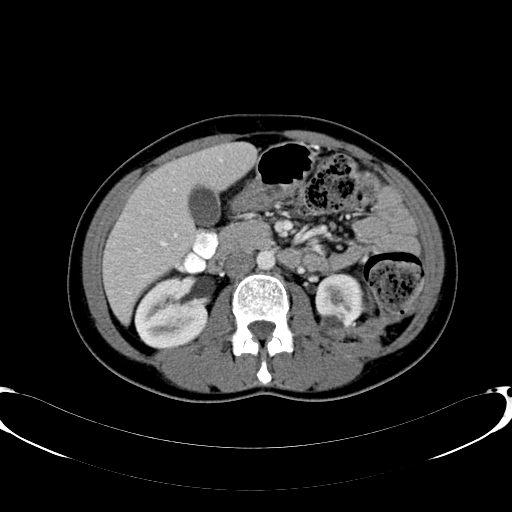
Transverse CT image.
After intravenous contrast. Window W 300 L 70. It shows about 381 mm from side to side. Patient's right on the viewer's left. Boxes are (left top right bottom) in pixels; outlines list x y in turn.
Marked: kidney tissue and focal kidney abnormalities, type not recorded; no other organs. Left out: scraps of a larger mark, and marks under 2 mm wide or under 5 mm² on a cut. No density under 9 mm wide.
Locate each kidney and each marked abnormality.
Right kidney tissue: (133 278 209 349); the slice crosses its interpolar region. Left kidney tissue: outline (336 275 351 276 354 278 361 290 362 306 359 316 354 321 353 326 344 326 343 322 338 317 335 316 321 316 316 306 316 296 319 290 320 283 321 284 324 280).
Abnormality of the left kidney, posterior part, 4.8 x 2.2 cm, outline (323 315 331 315 339 317 343 321 345 326 359 327 362 326 363 323 370 320 379 320 385 325 379 340 373 342 363 340 365 338 362 336 355 335 354 333 356 331 355 331 343 331 335 337 330 335 324 336 320 331 320 322); about 45 HU inside, darker than the nearby kidney tissue (about 145 HU). Abnormality of the left kidney, 1.9 x 0.8 cm, at (363 288 374 316).
No abnormality is recorded in the right kidney on this cut.
Impression: two separate marked areas on this image, the largest 4.8 x 2.2 cm on the left.